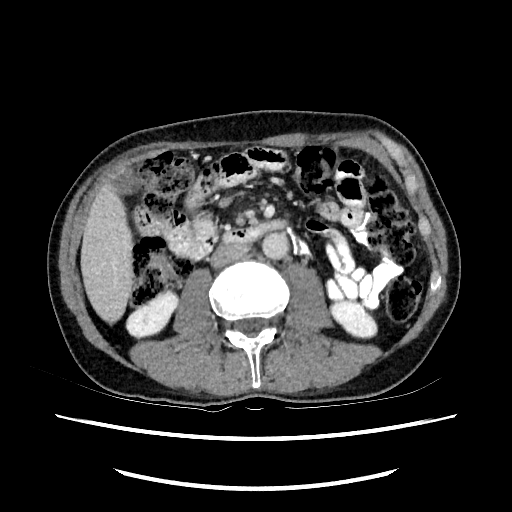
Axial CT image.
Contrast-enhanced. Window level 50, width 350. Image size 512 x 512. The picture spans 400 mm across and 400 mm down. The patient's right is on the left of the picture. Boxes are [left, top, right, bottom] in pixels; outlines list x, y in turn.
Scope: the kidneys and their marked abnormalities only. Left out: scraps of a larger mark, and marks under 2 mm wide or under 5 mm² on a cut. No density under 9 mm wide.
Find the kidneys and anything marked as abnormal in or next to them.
Right kidney tissue: outline [165, 294, 176, 295, 178, 298, 177, 308, 171, 315, 166, 326, 150, 335, 144, 337, 135, 337, 130, 332, 129, 328, 126, 327, 127, 320, 128, 321, 129, 318, 135, 312, 142, 308, 146, 303]; the slice crosses its lower pole. Left kidney tissue: outline [345, 302, 352, 302, 355, 304, 358, 303, 363, 308, 365, 313, 373, 319, 376, 324, 376, 333, 373, 336, 371, 337, 356, 336, 345, 328, 333, 316, 332, 314, 333, 307], at the level of its lower pole.
No focal abnormality is marked in either kidney on this image.